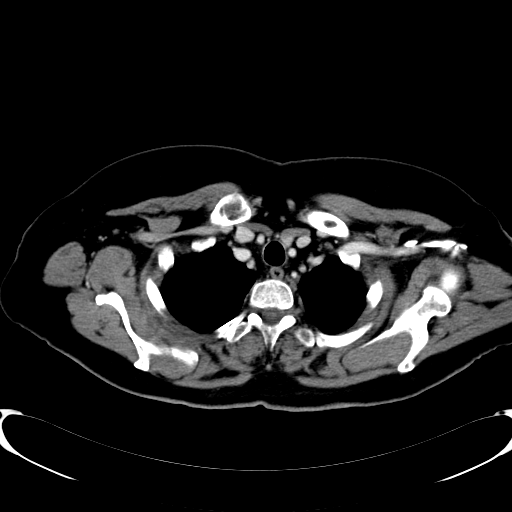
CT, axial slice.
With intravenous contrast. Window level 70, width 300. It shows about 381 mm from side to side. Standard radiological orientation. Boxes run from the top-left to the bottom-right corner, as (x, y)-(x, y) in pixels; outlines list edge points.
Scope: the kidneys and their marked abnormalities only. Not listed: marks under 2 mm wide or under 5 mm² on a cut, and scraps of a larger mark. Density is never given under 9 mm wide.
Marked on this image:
The slice lies above the level of the kidneys, by roughly 26 cm; no kidney tissue is cut.